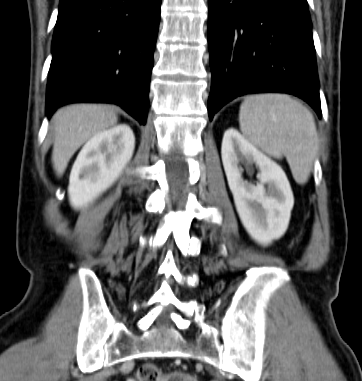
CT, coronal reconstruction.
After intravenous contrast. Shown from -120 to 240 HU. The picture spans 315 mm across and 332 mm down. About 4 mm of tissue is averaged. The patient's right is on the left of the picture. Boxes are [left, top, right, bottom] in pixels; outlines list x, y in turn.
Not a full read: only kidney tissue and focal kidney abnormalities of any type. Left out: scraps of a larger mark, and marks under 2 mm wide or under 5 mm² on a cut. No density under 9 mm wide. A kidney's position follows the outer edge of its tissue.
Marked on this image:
Right kidney [66, 122, 137, 210]. Left kidney tissue: [219, 125, 296, 248].
Abnormality of the right kidney, at [79, 174, 84, 179]; under 5 mm on this cut.
No focal abnormality is marked in the left kidney on this image.